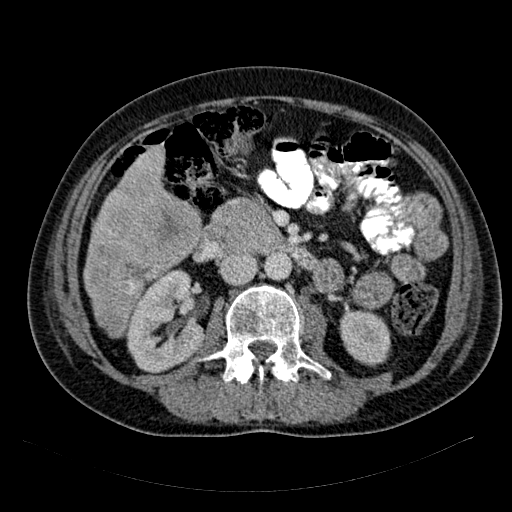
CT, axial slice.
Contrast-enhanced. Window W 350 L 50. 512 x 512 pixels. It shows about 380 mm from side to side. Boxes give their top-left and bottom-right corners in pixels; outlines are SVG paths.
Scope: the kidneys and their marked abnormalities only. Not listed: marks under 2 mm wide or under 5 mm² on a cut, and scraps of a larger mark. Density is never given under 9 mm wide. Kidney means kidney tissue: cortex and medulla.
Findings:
Right kidney tissue: outline M173 271L185 272L190 280V284L186 296L181 301H177L175 303V312L173 319L154 329L155 347L158 349H163L168 347L182 335L184 325H188L190 323H196L202 330L203 329L204 340L194 353L176 366L167 369L162 373H153L145 371L144 369H140L137 361V360L135 362L134 357L131 351L129 353V325L130 321L134 316L138 302L142 295L153 283L156 282L163 275Z; the slice crosses its interpolar region. Left kidney tissue: outline M354 312L367 313L378 317L389 329L392 338V344L387 359L383 362L379 364L362 363L360 361L355 360L347 351L341 333V322L346 314Z, cut through its lower pole.
No lesion is recorded in either kidney on this cut.